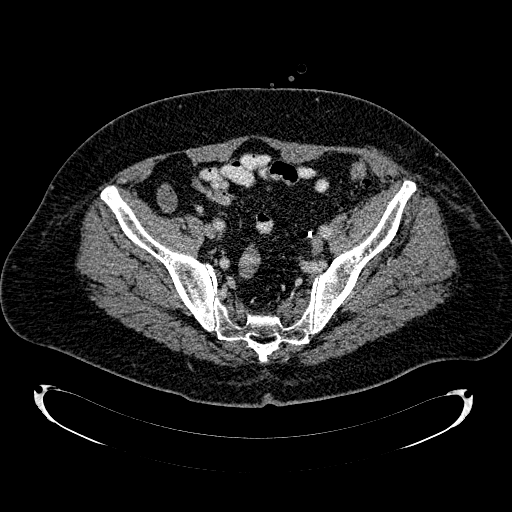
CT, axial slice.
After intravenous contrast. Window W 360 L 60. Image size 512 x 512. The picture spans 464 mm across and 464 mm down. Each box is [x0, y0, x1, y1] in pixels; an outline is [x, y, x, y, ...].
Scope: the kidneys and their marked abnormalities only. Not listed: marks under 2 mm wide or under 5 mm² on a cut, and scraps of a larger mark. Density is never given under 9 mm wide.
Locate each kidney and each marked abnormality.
This slice is about 12 cm below the level of the kidneys and shows no kidney.